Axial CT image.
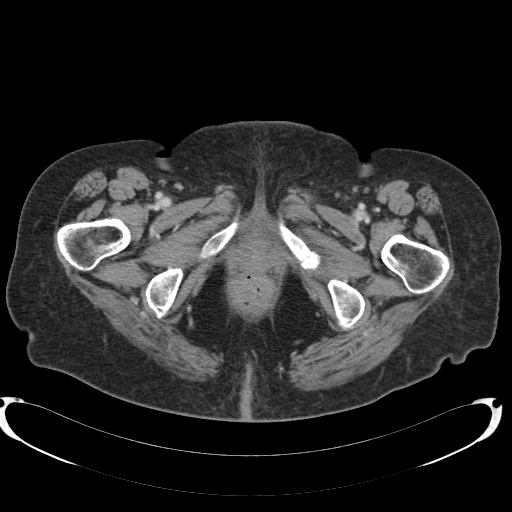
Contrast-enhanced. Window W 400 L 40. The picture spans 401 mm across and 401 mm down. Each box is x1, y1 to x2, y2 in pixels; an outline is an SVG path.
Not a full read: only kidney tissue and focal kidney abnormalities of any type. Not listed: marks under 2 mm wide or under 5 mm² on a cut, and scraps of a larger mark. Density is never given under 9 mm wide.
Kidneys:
The slice lies below the level of the kidneys, by about 18 cm; no kidney tissue is cut.